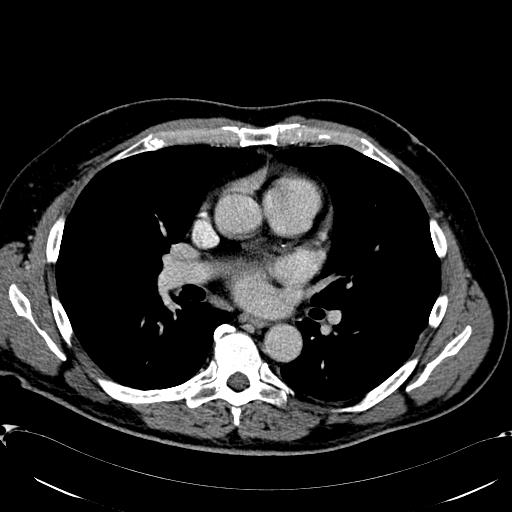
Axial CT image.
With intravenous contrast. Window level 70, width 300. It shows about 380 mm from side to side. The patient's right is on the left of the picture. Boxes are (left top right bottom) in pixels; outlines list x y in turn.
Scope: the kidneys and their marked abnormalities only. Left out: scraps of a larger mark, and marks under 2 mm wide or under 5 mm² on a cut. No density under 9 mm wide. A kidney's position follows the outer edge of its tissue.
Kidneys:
No kidney is on this slice, which lies roughly 15 cm above the level of the kidney.